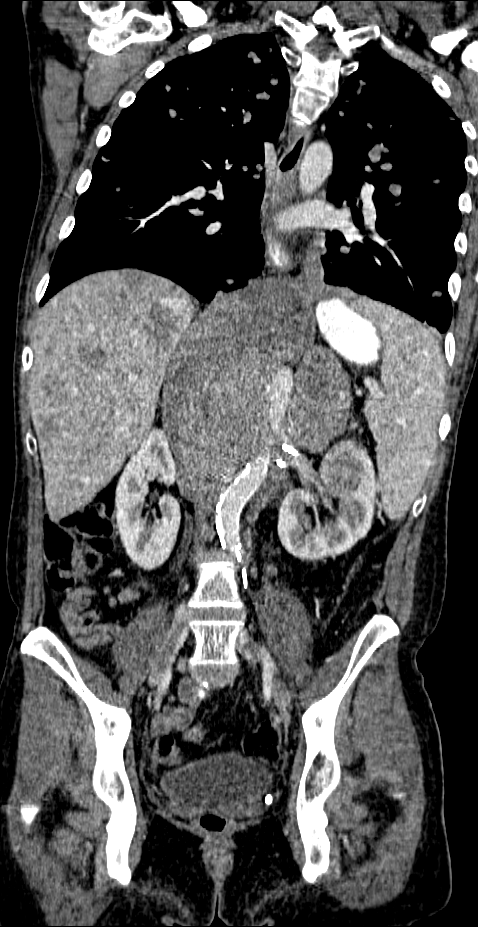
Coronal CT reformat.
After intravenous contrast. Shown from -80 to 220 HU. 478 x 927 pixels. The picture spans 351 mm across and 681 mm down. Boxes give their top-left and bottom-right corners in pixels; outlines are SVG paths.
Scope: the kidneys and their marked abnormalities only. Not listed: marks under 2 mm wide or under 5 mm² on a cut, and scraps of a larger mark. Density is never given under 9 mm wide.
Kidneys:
The right renal parenchyma is at x1=114 y1=429 x2=183 y2=570. The left renal parenchyma is at x1=277 y1=441 x2=378 y2=562.
No lesion is recorded in either kidney on this cut.